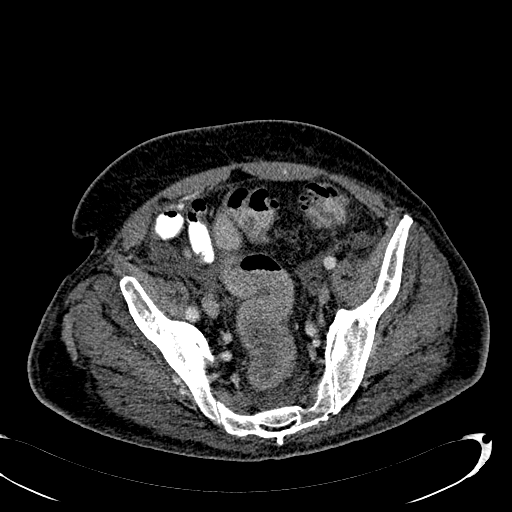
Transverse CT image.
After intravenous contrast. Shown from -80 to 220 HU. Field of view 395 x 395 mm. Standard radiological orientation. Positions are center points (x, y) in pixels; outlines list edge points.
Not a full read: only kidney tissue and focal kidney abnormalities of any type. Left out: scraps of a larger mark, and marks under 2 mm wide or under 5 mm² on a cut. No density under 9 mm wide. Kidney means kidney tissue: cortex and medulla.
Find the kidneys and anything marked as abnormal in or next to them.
No kidney is on this slice, which lies about 6 cm below the level of the kidneys.